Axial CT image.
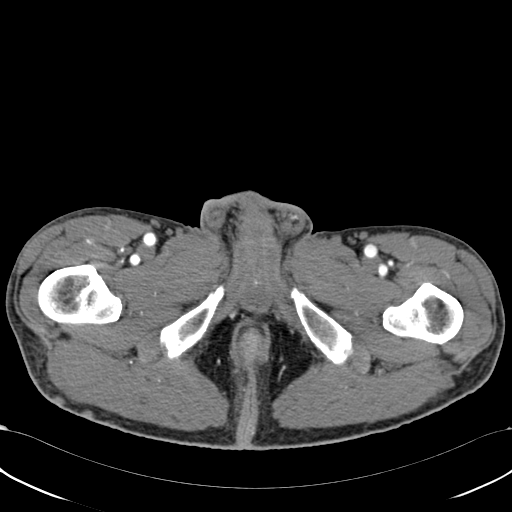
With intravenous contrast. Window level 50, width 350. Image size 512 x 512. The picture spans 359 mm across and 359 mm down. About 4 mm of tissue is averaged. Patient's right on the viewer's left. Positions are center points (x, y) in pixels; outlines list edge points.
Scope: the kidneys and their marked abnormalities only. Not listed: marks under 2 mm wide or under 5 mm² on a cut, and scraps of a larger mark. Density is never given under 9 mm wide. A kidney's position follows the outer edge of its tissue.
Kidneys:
The slice lies below the level of the kidney, by roughly 22 cm; no kidney tissue is cut.